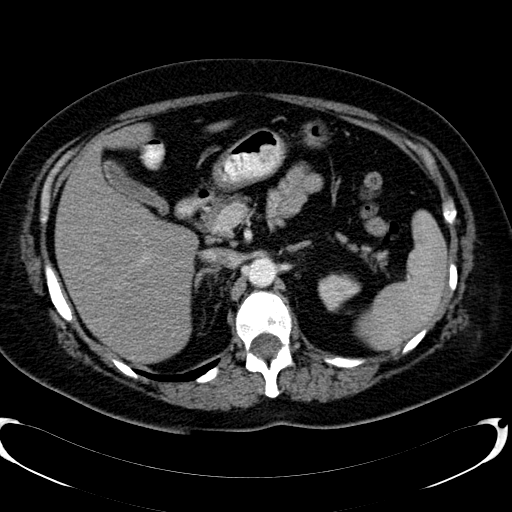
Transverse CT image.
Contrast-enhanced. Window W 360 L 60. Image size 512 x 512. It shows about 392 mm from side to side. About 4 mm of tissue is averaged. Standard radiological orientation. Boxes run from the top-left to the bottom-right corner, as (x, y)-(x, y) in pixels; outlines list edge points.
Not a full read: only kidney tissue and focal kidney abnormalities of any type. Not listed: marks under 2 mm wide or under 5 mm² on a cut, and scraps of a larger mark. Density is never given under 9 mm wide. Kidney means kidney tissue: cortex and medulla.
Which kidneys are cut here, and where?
No right kidney on this image. Left kidney tissue: (316, 271)-(362, 313), at the level of its upper pole.
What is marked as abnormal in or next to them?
The left kidney shows no marked focal lesion here.